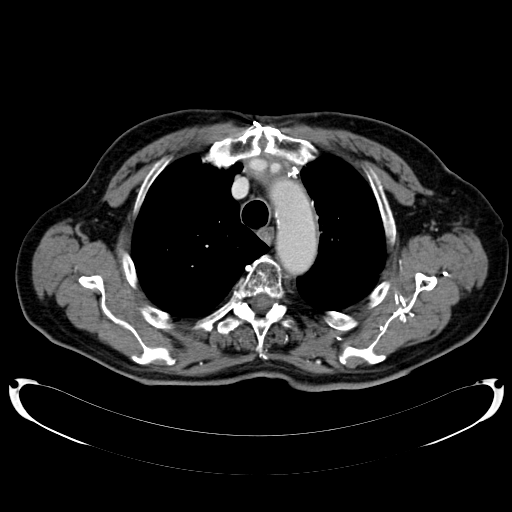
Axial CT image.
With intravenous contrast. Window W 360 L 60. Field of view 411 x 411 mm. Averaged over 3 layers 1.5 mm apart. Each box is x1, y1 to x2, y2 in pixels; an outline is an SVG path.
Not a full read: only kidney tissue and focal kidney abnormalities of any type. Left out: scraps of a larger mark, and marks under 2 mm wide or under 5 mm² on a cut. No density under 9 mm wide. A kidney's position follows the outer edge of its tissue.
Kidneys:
The slice lies above the level of the kidneys, by about 22 cm; no kidney tissue is cut.